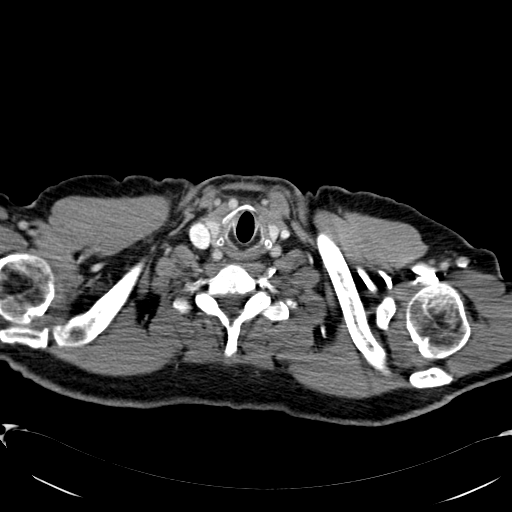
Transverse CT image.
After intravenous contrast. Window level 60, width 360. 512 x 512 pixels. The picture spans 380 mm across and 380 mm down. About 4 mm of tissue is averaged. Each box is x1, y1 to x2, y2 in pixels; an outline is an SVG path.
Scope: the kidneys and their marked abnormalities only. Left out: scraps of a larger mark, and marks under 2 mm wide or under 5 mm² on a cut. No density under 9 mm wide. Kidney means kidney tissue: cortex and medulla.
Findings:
This slice is roughly 30 cm above the level of the kidney and shows no kidney.